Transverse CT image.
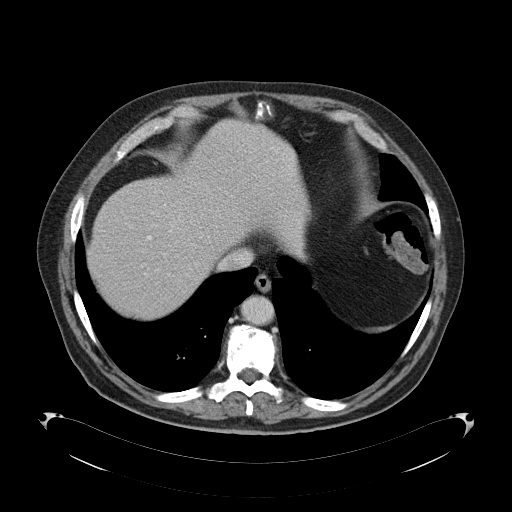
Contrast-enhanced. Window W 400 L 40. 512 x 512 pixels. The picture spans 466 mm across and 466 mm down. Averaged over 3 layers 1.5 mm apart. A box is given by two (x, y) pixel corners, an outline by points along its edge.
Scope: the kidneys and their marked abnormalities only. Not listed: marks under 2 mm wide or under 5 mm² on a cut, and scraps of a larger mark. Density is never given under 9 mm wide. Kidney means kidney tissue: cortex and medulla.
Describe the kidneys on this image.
The slice lies above the level of the kidneys, by roughly 9 cm; no kidney tissue is cut.